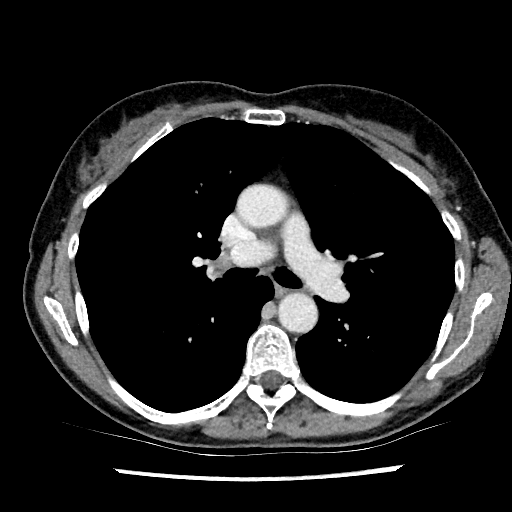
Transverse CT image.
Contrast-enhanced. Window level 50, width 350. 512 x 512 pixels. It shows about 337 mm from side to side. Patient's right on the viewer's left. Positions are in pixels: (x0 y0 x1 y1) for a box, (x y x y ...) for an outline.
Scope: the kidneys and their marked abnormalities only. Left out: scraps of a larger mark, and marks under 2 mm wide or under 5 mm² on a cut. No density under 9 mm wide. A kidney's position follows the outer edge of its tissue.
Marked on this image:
This slice is about 16 cm above the level of the kidneys and shows no kidney.